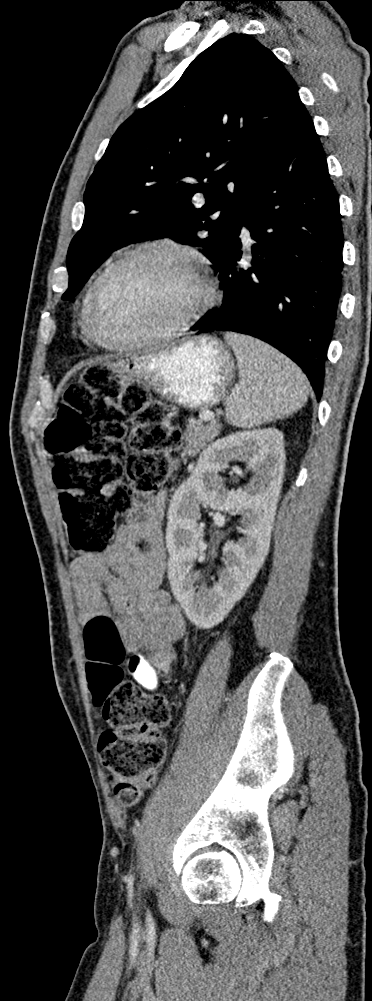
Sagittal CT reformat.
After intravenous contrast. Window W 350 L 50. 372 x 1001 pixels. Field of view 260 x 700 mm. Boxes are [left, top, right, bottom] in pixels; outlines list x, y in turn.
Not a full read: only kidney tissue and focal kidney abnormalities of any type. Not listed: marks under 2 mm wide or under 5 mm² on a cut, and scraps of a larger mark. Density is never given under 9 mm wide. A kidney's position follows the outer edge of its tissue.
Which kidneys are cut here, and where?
Left kidney tissue: [164, 425, 288, 632].
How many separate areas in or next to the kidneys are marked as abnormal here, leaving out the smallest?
None.
The left kidney shows no marked lesion here.